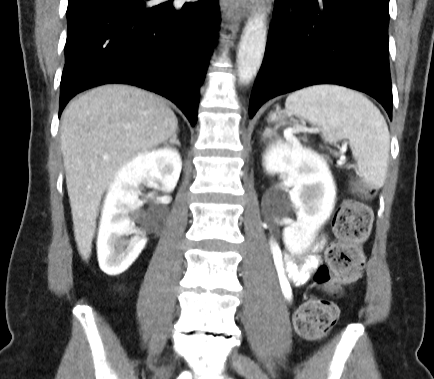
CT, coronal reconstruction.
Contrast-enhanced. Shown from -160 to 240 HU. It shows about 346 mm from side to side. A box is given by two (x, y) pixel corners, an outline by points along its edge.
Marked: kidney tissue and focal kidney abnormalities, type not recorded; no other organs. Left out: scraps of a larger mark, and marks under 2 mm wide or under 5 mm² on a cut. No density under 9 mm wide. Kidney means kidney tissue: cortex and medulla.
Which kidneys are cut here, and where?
Right kidney tissue: (95, 146)-(184, 277). The left renal parenchyma is at (263, 143)-(338, 256).
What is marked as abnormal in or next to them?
No focal abnormality is marked in either kidney on this image.